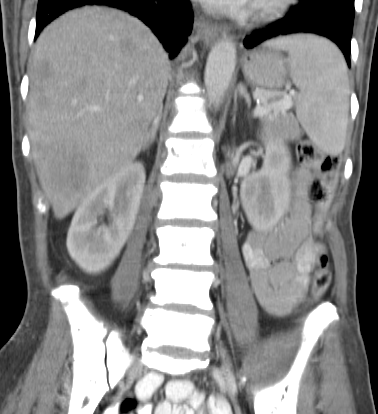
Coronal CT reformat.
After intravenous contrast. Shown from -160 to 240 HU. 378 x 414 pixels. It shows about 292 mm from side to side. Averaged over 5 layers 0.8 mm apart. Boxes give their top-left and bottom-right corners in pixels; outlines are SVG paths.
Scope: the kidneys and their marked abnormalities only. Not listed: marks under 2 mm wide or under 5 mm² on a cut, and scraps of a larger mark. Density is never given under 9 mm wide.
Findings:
Right kidney x1=65 y1=160 x2=147 y2=274. Left kidney tissue: x1=239 y1=128 x2=296 y2=233.
No focal abnormality is recorded in either kidney on this cut.